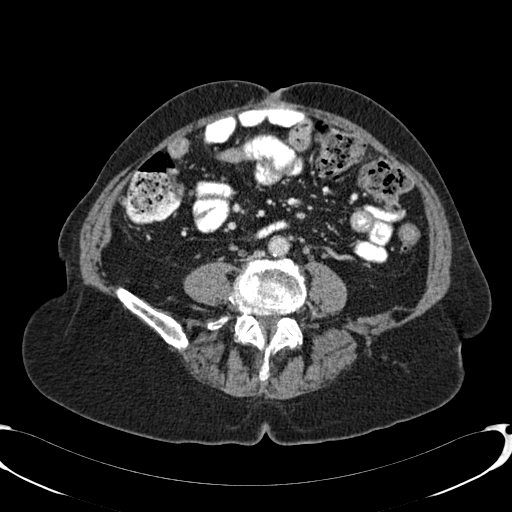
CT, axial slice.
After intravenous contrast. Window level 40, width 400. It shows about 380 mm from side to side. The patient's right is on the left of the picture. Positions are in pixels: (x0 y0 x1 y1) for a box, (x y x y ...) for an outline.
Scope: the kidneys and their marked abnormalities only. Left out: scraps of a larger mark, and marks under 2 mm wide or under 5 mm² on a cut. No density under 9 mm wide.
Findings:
No kidney is on this slice, which lies less than 3 cm below the level of the kidneys.